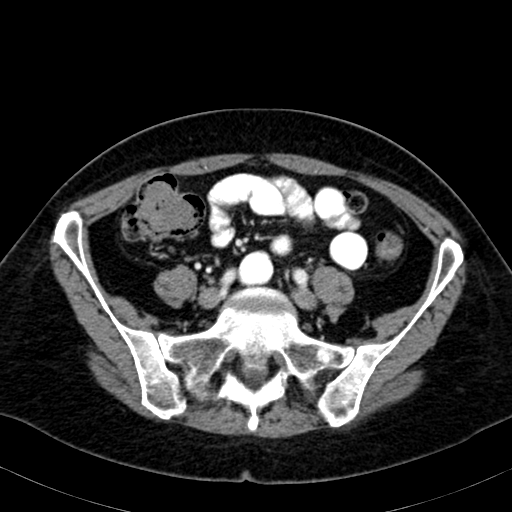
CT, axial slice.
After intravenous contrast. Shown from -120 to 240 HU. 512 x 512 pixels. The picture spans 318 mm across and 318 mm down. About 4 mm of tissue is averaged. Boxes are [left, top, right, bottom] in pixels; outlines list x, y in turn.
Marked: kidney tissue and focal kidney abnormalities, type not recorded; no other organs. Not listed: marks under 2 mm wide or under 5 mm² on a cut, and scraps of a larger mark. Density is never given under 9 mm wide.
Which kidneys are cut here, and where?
The slice lies below the level of the kidneys, by about 8 cm; no kidney tissue is cut.
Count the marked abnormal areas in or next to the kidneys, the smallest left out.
None.